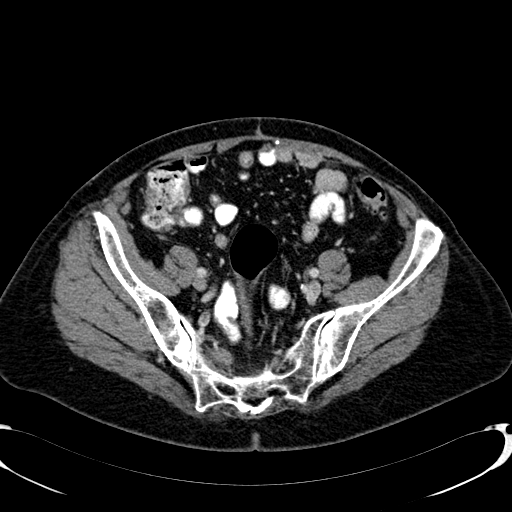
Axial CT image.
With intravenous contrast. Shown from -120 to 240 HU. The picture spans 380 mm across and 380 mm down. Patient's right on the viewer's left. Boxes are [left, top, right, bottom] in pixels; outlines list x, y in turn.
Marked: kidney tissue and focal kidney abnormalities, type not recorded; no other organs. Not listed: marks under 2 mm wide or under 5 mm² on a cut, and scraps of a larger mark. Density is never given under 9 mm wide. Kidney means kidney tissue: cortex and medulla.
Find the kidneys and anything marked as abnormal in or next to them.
No kidney is on this slice, which lies roughly 8 cm below the level of the kidneys.